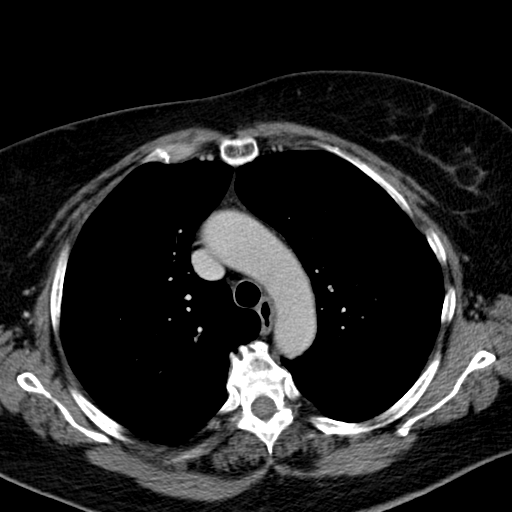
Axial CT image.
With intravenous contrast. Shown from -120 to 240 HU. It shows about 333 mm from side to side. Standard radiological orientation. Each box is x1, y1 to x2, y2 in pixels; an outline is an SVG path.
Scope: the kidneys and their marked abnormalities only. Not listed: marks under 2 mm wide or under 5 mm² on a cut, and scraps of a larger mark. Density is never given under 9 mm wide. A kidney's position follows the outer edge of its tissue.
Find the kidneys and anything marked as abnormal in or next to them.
This slice is about 18 cm above the level of the kidneys and shows no kidney.